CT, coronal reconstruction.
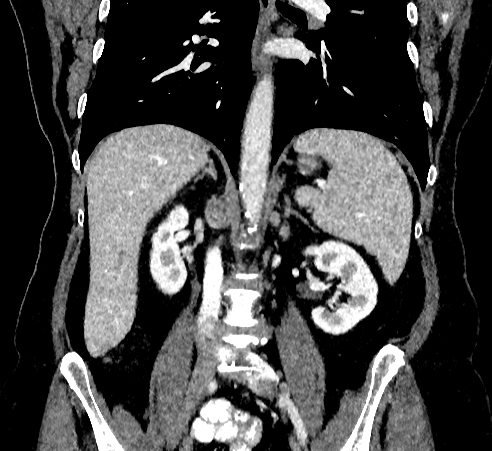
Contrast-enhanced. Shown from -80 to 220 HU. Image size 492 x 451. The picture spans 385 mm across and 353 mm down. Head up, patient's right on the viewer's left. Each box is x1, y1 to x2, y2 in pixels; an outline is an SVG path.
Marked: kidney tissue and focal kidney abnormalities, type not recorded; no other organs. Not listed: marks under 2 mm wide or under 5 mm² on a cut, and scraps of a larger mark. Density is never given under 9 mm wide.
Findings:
The right renal parenchyma is at x1=149 y1=206 x2=190 y2=297. Left kidney x1=304 y1=238 x2=381 y2=336.
No lesion is recorded in either kidney on this cut.